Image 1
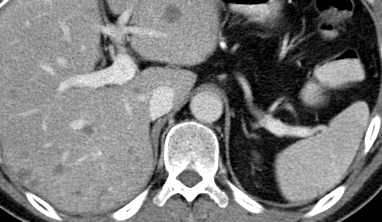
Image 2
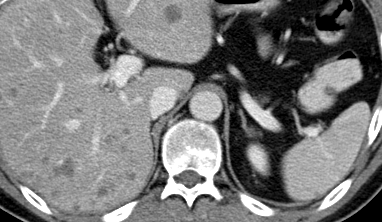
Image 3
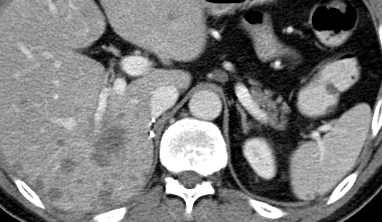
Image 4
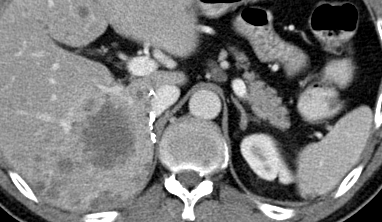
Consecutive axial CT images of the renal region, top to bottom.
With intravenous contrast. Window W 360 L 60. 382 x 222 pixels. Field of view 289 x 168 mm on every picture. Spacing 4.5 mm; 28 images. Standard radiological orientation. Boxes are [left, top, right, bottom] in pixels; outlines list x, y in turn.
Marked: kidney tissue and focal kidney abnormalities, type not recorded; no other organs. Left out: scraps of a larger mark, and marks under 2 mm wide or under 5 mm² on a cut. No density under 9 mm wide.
Left kidney: first seen on image 2. Image 3: left kidney [242, 136, 279, 181]. Images 1 to 4: no focal lesion recorded.
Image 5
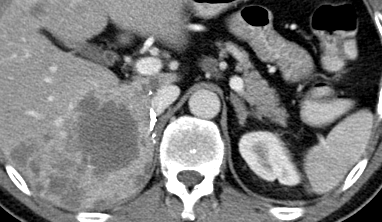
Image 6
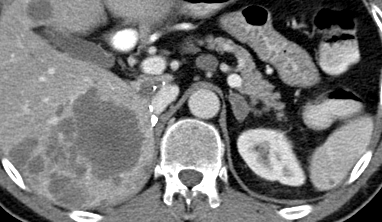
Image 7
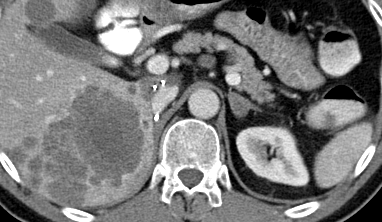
On image 6, left kidney [236, 127, 306, 188]. Images 5 to 7: no focal lesion recorded.
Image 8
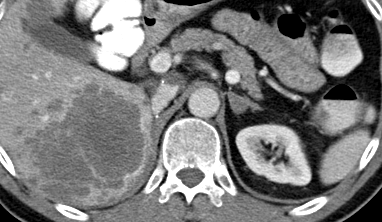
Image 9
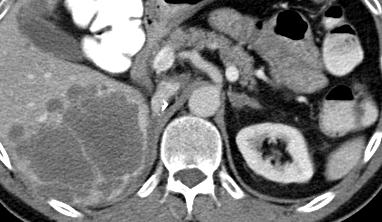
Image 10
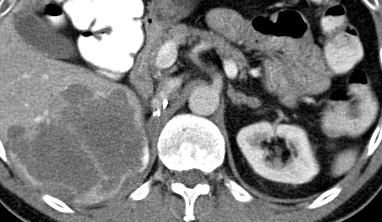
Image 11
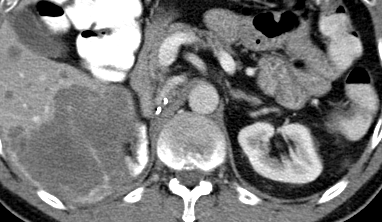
On image 10, left kidney [235, 120, 320, 187]. The left kidney shows a focal lesion that goes on past image 11.
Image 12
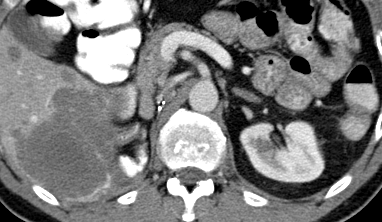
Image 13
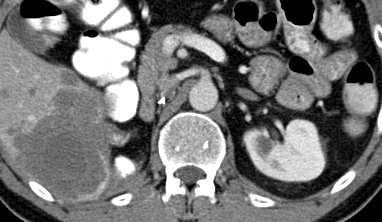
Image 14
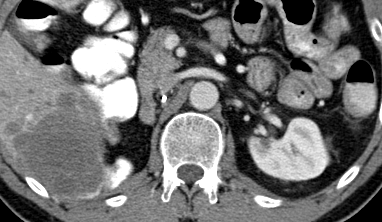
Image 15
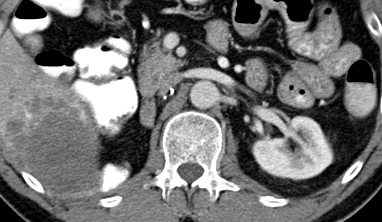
Image 13: left kidney outline [293, 120, 307, 120, 315, 125, 316, 129, 318, 130, 320, 144, 322, 145, 324, 156, 326, 157, 326, 166, 324, 167, 323, 173, 318, 178, 312, 179, 311, 181, 307, 182, 281, 181, 280, 179, 269, 177, 268, 175, 263, 174, 255, 167, 253, 162, 251, 161, 244, 141, 246, 132, 248, 132, 251, 129, 261, 129, 264, 134, 267, 133, 269, 134, 269, 137, 264, 135, 261, 136, 258, 139, 258, 147, 263, 153, 267, 154, 272, 149, 273, 146, 280, 145, 285, 141, 287, 125]. 14 mm focal lesion of the left kidney, medial interpolar region, seen from image 11 to 14; on image 13 it is at [257, 134, 273, 155]; attenuation near 25 HU, lower than the kidney tissue beside it (about 155 HU).
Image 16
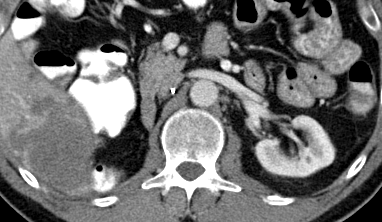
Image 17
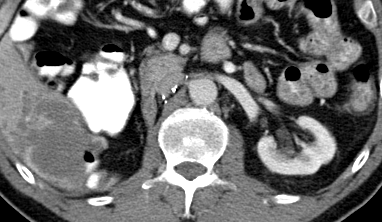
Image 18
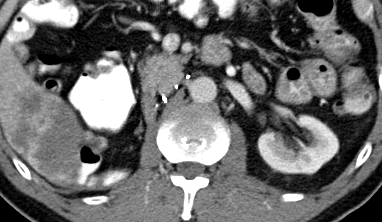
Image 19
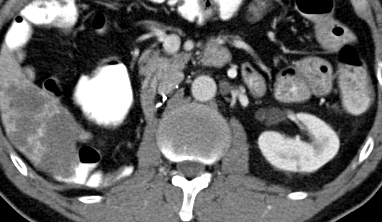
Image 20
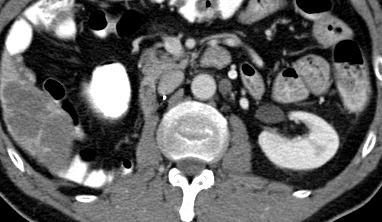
Image 18: left kidney [256, 114, 341, 176]. 5 mm focal lesion of the left kidney, posterior part, at the junction of the lower pole and interpolar region, on image 19 at [296, 163, 301, 169].
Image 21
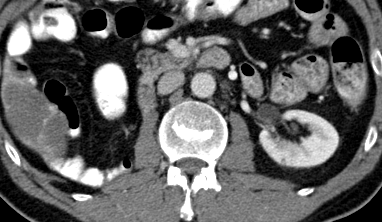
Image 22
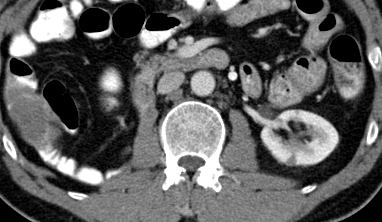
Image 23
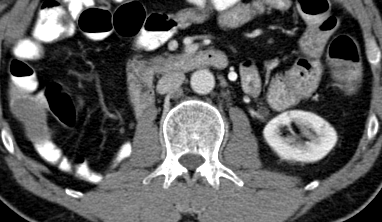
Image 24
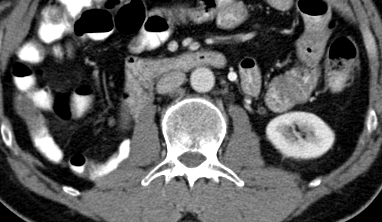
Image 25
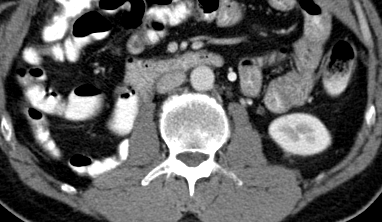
On image 21, left kidney [257, 108, 341, 169]. Focal lesion of the left kidney, seen on image 21, [280, 158, 286, 163]; smaller than 5 mm in this plane. Left renal focal lesion, on image 22 at [294, 109, 300, 115]; under 5 mm on this cut. Left renal focal lesion, on image 23 at [286, 111, 291, 117]; smaller than 5 mm in this plane. Focal lesion of the left kidney, posteromedial lower pole, 9 mm, seen from image 22 to 23; on image 22 it is at [286, 153, 298, 166].
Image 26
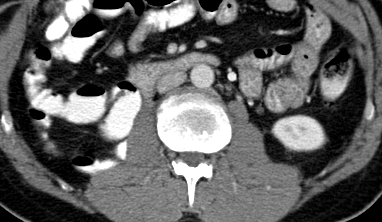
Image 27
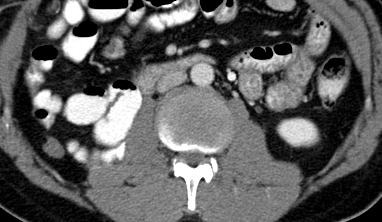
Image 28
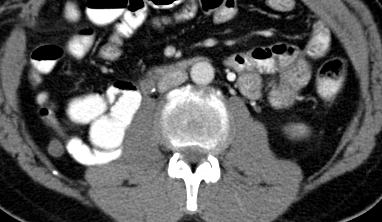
Image 28: left kidney [283, 122, 312, 140]. The left kidney ends on image 28.
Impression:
The right renal fossa holds no kidney.
The left kidney measures about 13 cm from pole to pole (tissue volume about 170 mL), with six marked focal lesions seen on these images.